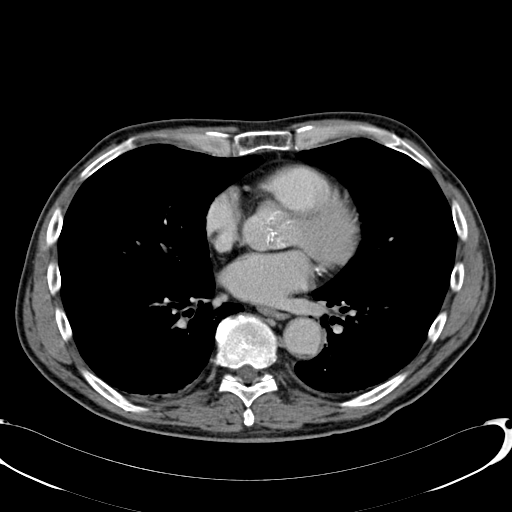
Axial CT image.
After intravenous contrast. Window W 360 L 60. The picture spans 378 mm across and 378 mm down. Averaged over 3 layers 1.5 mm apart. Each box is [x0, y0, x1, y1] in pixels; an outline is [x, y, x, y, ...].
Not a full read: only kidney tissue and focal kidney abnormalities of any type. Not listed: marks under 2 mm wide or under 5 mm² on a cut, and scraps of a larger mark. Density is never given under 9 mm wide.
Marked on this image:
The slice lies above the level of the kidneys, by about 12 cm; no kidney tissue is cut.